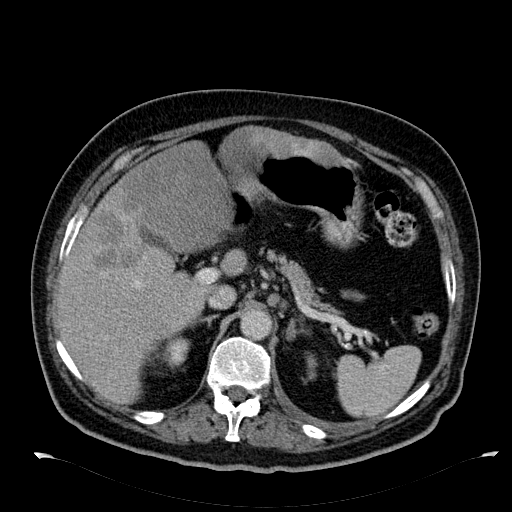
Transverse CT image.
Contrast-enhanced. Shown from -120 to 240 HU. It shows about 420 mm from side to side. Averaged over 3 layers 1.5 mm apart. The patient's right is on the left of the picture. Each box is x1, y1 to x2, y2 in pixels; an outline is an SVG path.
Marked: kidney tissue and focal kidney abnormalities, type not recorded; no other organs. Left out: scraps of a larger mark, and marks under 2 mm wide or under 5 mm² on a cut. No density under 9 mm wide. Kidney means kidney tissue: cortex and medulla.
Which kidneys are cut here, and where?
Right kidney tissue: x1=154 y1=338 x2=190 y2=365, cut through its upper third. Left kidney x1=305 y1=354 x2=318 y2=379.
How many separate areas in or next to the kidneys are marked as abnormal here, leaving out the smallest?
None to list on this cut.
No focal abnormality is marked in the left kidney on this image.